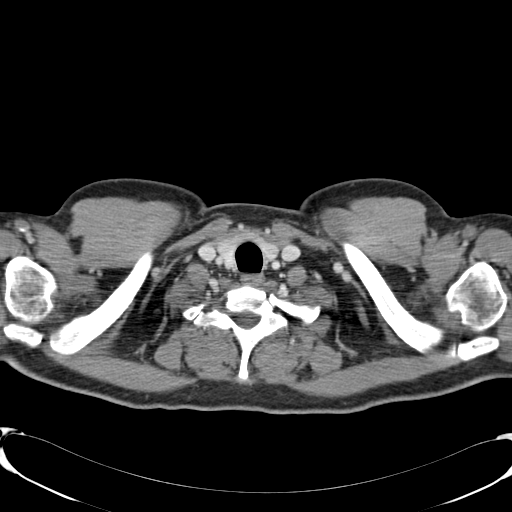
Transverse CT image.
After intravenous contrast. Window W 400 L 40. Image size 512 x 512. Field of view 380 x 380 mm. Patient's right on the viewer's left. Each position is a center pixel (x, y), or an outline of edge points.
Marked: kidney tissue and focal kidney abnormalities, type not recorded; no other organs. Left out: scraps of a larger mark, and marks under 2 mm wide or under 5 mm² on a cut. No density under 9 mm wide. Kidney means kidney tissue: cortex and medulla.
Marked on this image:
The slice lies above the level of the kidneys, by about 26 cm; no kidney tissue is cut.